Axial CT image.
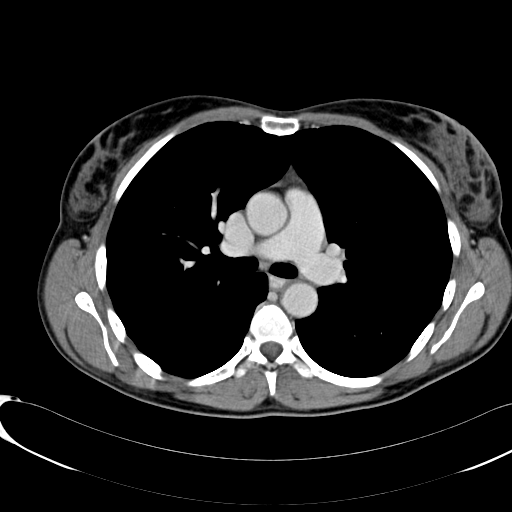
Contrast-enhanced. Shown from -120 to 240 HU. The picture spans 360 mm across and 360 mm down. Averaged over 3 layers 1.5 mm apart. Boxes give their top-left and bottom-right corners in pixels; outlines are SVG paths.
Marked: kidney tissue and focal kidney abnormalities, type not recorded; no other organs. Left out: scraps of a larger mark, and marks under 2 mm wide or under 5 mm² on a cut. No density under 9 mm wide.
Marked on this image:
The slice lies above the level of the kidneys, by about 13 cm; no kidney tissue is cut.